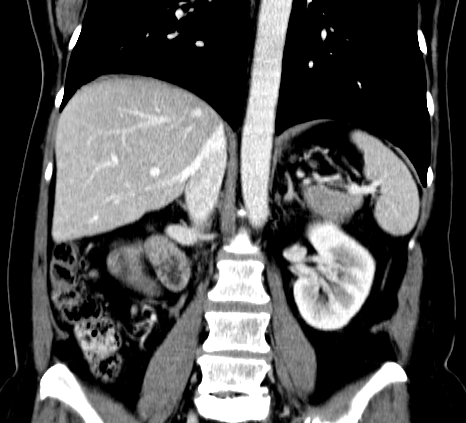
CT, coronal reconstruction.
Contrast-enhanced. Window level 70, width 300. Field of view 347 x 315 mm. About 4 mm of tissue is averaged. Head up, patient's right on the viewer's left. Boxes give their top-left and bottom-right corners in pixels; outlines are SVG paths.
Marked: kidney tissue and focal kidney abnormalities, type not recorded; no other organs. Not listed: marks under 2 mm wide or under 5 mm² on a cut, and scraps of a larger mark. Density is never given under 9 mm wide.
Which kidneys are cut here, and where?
Right kidney tissue: x1=126 y1=244 x2=144 y2=258. The left renal parenchyma is at x1=291 y1=221 x2=377 y2=333.
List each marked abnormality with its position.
No focal abnormality is marked in either kidney on this image.